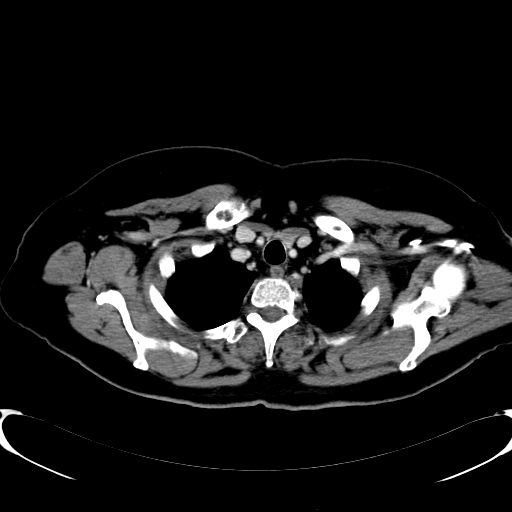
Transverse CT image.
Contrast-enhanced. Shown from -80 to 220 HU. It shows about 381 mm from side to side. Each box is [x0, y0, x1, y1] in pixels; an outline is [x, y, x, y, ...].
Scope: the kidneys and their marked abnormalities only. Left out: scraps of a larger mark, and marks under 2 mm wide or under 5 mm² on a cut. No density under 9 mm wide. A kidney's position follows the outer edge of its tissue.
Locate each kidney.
No kidney is on this slice, which lies roughly 27 cm above the level of the kidneys.
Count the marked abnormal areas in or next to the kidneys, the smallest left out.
None.